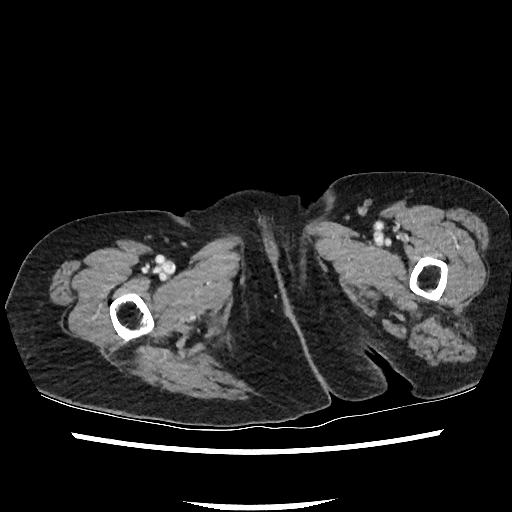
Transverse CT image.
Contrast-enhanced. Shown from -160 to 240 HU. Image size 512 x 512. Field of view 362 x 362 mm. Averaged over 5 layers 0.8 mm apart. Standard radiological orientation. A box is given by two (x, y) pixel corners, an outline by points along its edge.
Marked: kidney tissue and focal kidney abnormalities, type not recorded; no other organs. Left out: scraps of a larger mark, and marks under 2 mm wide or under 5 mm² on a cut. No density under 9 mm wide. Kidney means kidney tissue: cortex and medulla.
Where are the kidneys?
The slice lies below the level of the kidneys, by about 23 cm; no kidney tissue is cut.
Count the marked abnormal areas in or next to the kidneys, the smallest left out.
None.